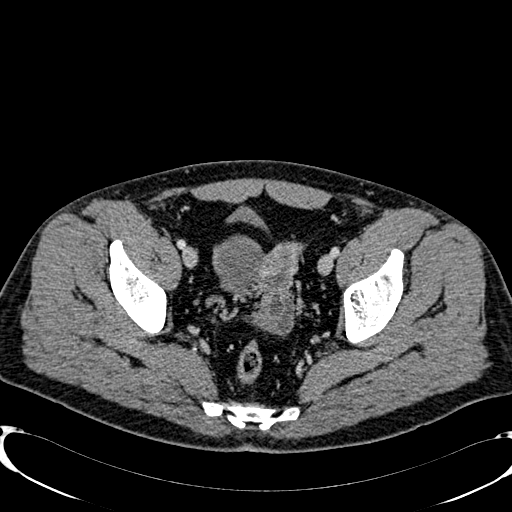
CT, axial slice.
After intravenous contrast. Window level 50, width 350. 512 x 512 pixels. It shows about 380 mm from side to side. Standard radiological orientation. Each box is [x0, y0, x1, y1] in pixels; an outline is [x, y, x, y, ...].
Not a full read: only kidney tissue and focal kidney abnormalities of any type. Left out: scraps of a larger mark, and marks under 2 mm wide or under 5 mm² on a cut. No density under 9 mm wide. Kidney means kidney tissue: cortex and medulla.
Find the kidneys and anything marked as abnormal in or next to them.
The slice lies below the level of the kidneys, by about 18 cm; no kidney tissue is cut.